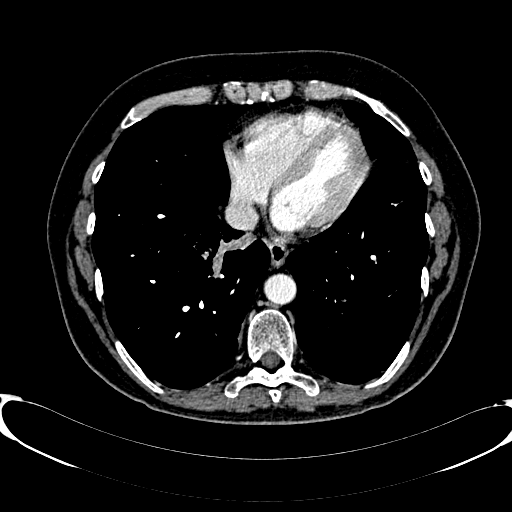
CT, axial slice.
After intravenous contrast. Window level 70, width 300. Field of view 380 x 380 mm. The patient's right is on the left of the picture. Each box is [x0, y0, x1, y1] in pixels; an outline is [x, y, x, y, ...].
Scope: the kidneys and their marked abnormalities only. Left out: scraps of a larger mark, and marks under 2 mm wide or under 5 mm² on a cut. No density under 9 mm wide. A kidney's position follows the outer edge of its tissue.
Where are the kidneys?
This slice is roughly 10 cm above the level of the kidneys and shows no kidney.
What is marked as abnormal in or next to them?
None.